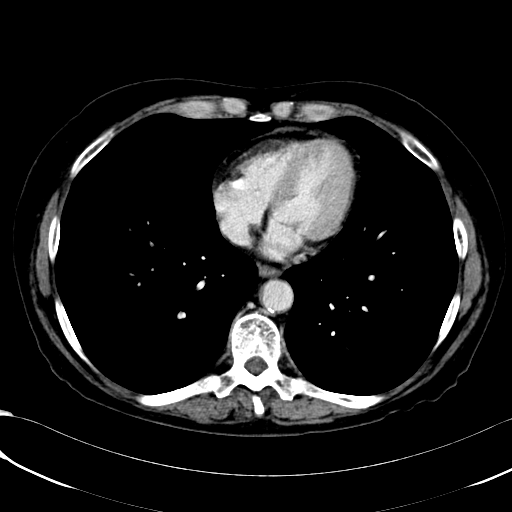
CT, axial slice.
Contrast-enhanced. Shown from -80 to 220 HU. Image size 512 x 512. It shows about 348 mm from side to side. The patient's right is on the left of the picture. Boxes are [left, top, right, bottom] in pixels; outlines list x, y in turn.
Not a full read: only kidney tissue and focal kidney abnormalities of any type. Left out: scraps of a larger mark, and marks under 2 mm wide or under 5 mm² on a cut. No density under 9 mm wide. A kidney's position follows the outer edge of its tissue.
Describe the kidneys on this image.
The slice lies above the level of the kidneys, by roughly 9 cm; no kidney tissue is cut.